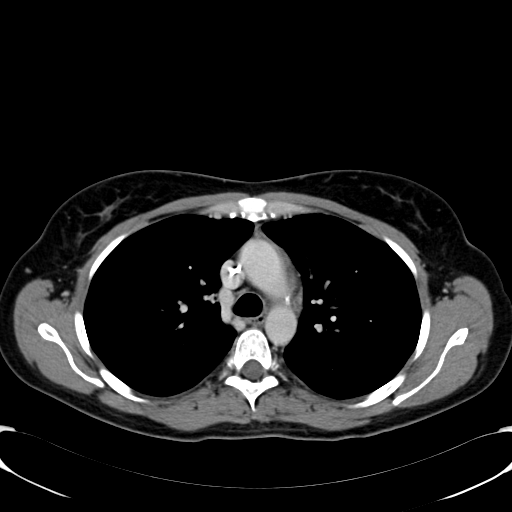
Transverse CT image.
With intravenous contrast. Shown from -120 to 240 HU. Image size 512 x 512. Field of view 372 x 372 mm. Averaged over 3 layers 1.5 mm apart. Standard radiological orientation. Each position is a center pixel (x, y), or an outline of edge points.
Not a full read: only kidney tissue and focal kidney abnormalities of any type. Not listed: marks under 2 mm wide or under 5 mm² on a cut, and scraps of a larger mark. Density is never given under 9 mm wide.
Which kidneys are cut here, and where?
The slice lies above the level of the kidneys, by roughly 14 cm; no kidney tissue is cut.
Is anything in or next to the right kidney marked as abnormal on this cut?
No.
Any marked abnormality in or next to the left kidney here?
No.